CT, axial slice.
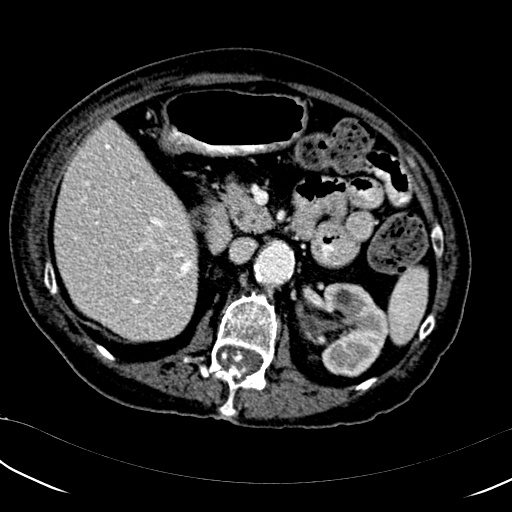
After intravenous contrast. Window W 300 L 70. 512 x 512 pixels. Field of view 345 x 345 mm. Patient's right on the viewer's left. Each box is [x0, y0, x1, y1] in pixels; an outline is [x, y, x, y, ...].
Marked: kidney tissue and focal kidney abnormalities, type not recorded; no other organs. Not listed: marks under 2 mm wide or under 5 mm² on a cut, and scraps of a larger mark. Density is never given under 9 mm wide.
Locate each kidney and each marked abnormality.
The right kidney is absent. Left kidney [319, 281, 389, 379], cut through its interpolar region.
The left kidney has a lesion of 1.2 x 1.1 cm, anterior part, at [335, 287, 353, 306]; attenuation near 10 HU, close to water in density.